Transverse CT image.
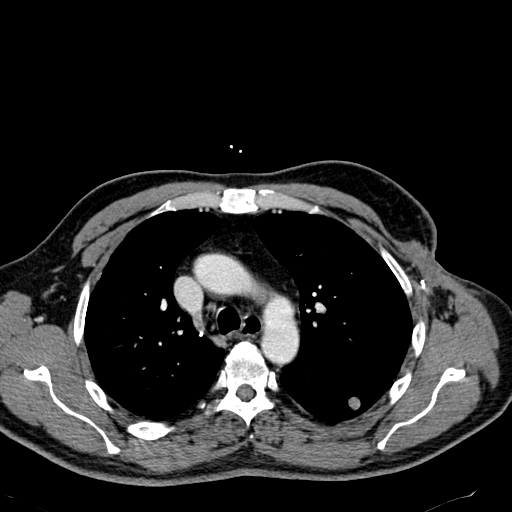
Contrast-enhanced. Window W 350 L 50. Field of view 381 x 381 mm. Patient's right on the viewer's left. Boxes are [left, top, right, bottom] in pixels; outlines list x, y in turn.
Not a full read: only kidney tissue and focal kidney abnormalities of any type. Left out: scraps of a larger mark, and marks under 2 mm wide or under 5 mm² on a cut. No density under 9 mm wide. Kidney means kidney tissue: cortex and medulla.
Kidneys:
The slice lies above the level of the kidneys, by roughly 18 cm; no kidney tissue is cut.